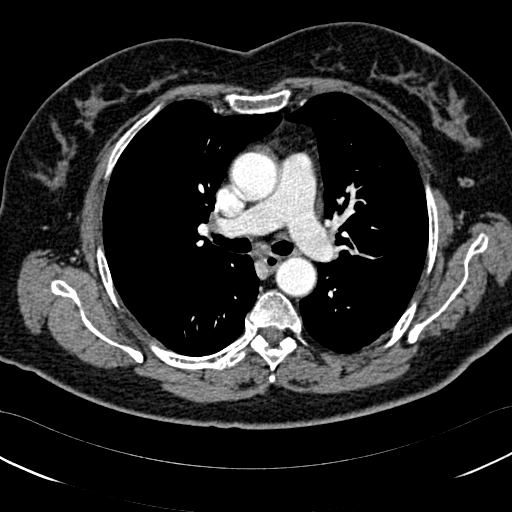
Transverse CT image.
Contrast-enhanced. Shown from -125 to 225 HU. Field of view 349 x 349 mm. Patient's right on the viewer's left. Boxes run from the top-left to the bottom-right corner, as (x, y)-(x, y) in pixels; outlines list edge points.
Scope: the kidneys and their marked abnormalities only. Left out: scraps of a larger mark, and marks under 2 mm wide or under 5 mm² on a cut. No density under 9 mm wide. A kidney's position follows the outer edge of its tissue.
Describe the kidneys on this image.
The slice lies above the level of the kidneys, by roughly 12 cm; no kidney tissue is cut.